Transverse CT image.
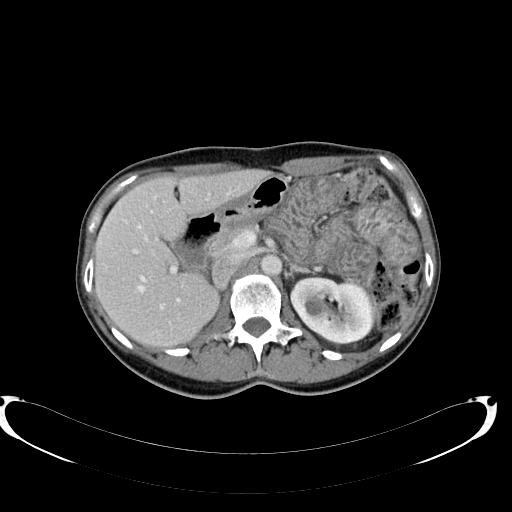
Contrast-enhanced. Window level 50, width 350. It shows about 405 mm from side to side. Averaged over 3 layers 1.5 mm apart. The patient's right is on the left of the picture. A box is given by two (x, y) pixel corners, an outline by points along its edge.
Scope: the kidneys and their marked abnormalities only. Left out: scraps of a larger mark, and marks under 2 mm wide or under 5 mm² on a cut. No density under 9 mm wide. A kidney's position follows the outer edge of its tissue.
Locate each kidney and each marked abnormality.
There is no right kidney. Left kidney tissue: (289, 276)-(374, 345).
| Finding | Site and notes | Size | Density | Location |
|---|---|---|---|---|
| abnormality, left kidney | medial part | 15 x 11 mm | average density 30 HU, lower than the kidney tissue beside it (about 125 HU) | (304, 300)-(322, 317) |